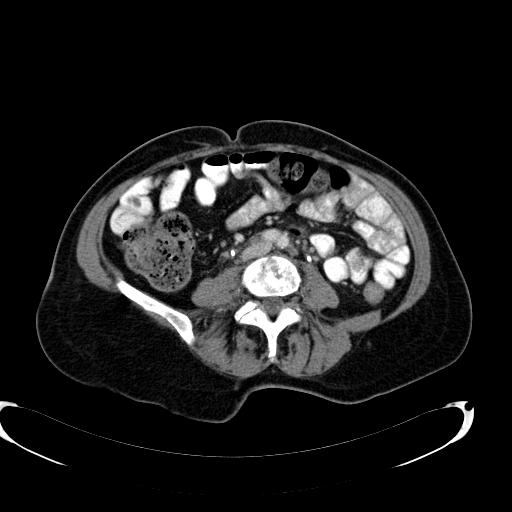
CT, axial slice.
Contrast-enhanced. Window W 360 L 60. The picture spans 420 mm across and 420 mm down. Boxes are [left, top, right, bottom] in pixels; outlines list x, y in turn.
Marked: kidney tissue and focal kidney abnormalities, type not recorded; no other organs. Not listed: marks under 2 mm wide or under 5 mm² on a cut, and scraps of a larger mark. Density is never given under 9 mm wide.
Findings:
No kidney is on this slice, which lies roughly 3 cm below the level of the kidneys.